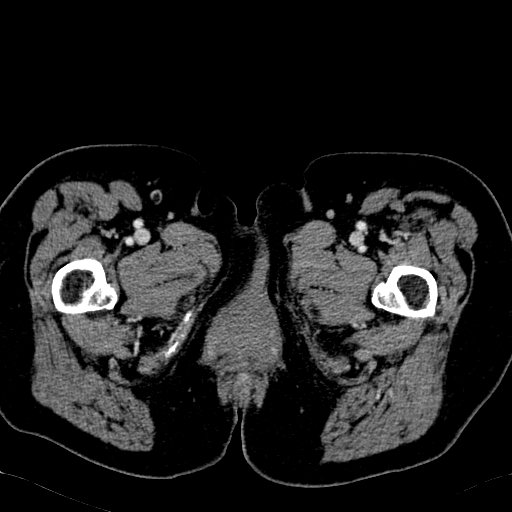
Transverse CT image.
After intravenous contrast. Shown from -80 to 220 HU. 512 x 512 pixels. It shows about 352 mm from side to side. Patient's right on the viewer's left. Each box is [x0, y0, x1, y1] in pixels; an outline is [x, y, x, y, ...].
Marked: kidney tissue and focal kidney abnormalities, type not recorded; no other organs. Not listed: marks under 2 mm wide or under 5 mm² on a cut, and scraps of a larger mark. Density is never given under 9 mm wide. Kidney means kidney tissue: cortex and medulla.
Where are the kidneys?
No kidney is on this slice, which lies about 22 cm below the level of the kidney.
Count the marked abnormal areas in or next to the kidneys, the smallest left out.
None.